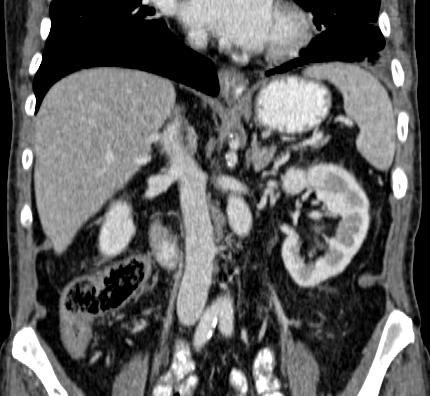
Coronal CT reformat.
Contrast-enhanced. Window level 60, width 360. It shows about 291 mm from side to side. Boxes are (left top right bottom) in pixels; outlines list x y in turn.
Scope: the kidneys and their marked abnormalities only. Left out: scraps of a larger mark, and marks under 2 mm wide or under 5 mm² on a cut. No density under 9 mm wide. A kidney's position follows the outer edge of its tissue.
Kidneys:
The right renal parenchyma is at (98 202 136 259). The left renal parenchyma is at (281 162 371 290).
No focal abnormality is marked in either kidney on this image.